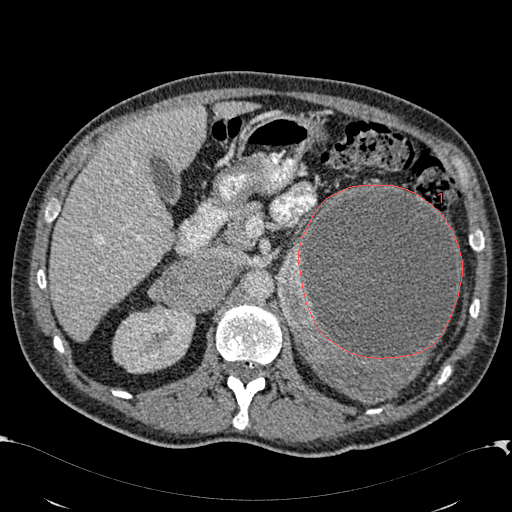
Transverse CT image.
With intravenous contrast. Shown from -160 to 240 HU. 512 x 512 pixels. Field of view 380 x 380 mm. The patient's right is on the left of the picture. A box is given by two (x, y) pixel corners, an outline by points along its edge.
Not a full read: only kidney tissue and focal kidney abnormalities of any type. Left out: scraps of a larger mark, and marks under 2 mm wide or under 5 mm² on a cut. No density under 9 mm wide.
Right kidney (111, 308)-(198, 376), cut through its upper pole. Left kidney tissue: outline (320, 203) (323, 204) (314, 217) (303, 239) (300, 251) (300, 264) (307, 301) (319, 328) (330, 339) (348, 350) (354, 353) (376, 357) (411, 354) (422, 350) (437, 341) (431, 356) (414, 381) (406, 389) (393, 394) (388, 397) (388, 399) (384, 399) (384, 401) (381, 402) (362, 403) (360, 400) (348, 396) (345, 392) (331, 382) (318, 375) (304, 361) (293, 341) (289, 331) (289, 327) (286, 323) (286, 318) (284, 318) (282, 308) (278, 299) (278, 276) (283, 263) (313, 210).
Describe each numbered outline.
1. Abnormality of the left kidney, 133 x 122 mm, mean about 15 HU, darker than the nearby kidney tissue (about 55 HU).